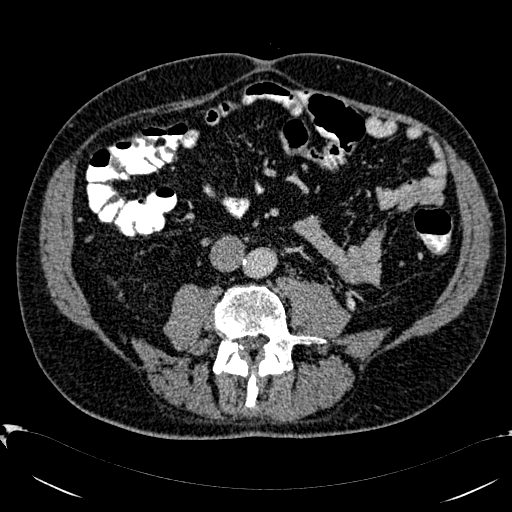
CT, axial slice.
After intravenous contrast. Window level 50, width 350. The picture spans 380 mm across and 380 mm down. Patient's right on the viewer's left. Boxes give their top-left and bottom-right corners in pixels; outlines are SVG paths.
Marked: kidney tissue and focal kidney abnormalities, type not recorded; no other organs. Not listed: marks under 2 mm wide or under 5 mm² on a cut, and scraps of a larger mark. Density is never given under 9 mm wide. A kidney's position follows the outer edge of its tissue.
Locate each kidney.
This slice is less than 3 cm below the level of the kidney and shows no kidney.
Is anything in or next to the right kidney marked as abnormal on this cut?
No.
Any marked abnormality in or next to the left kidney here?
No.